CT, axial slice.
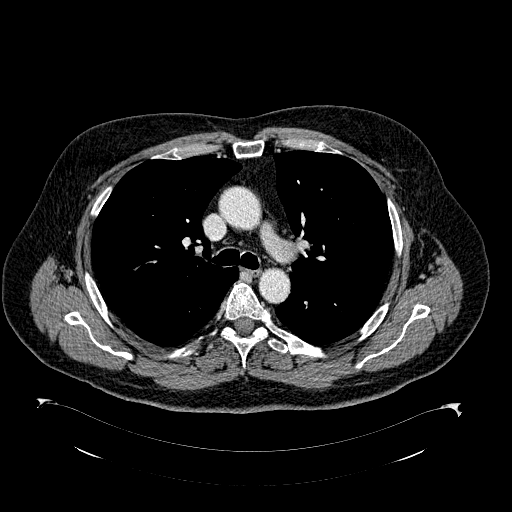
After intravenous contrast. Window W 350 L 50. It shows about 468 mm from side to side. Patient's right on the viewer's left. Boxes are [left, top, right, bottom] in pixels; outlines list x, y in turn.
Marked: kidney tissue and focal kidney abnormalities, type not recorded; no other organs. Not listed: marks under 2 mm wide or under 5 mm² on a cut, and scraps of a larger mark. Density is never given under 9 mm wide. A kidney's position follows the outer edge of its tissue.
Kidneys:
No kidney is on this slice, which lies about 17 cm above the level of the kidneys.